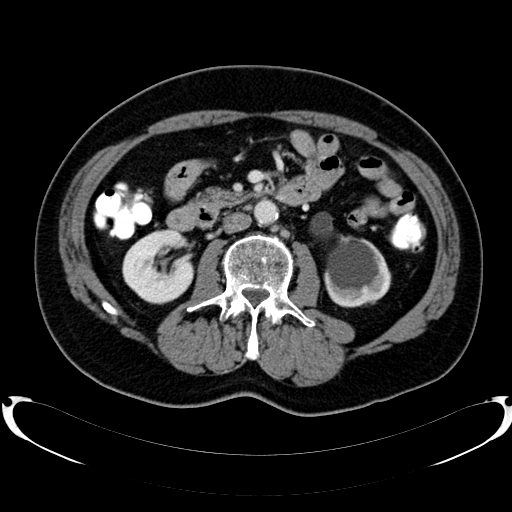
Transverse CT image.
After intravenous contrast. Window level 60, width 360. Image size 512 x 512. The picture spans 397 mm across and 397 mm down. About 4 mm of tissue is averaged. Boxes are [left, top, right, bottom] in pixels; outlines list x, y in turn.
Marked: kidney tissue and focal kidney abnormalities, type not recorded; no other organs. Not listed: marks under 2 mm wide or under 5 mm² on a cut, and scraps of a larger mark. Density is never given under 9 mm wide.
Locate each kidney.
The right renal parenchyma is at [121, 229, 195, 305]. Left kidney [323, 239, 393, 309].
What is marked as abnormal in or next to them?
No focal lesion is recorded in either kidney on this cut.